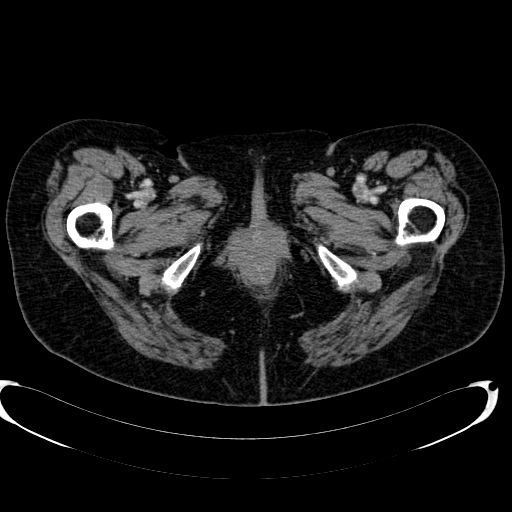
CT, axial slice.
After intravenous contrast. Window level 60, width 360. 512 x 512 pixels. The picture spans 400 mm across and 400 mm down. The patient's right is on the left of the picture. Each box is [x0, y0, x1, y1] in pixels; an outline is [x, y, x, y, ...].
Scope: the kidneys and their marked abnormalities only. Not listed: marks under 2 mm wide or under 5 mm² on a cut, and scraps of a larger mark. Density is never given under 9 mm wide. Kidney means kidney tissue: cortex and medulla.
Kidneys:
No kidney is on this slice, which lies about 20 cm below the level of the kidneys.